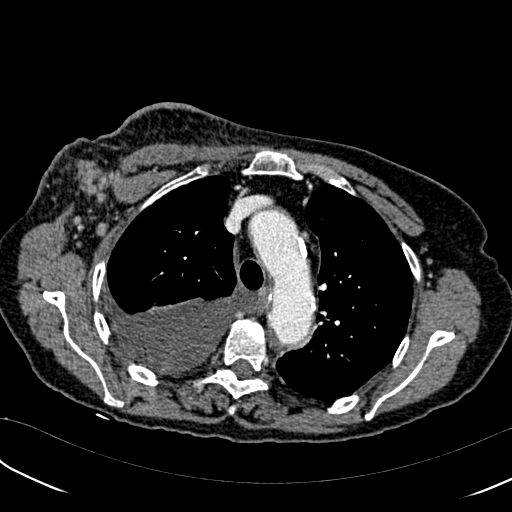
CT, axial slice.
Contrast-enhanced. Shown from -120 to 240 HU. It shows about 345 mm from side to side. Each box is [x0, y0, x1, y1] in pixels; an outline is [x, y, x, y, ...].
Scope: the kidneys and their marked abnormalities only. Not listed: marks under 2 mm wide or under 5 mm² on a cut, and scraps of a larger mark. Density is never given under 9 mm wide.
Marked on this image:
No kidney is on this slice, which lies roughly 18 cm above the level of the kidney.